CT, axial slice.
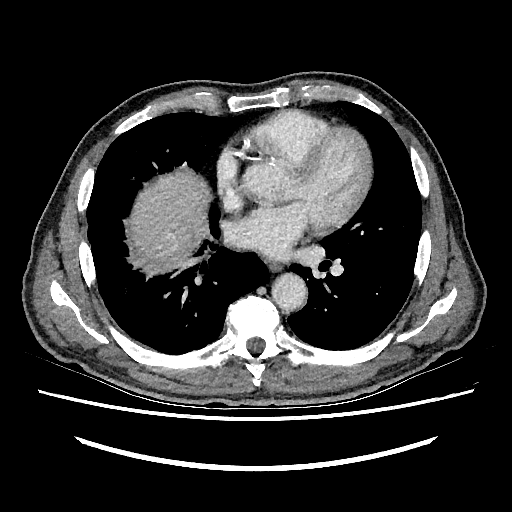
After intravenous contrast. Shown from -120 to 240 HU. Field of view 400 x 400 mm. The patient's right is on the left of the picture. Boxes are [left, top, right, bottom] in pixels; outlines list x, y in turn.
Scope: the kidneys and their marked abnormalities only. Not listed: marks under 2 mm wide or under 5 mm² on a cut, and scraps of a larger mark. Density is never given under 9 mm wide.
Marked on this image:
No kidney is on this slice, which lies roughly 9 cm above the level of the kidneys.